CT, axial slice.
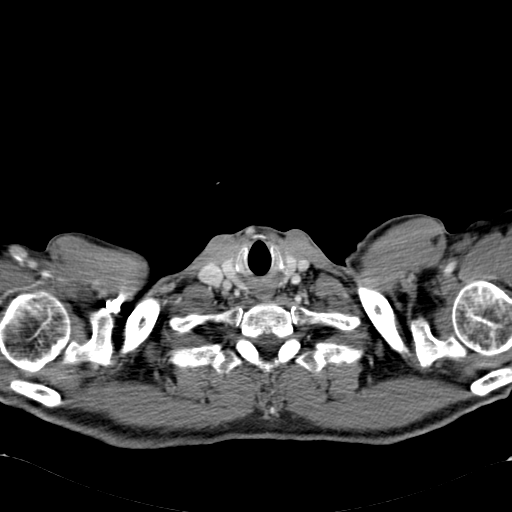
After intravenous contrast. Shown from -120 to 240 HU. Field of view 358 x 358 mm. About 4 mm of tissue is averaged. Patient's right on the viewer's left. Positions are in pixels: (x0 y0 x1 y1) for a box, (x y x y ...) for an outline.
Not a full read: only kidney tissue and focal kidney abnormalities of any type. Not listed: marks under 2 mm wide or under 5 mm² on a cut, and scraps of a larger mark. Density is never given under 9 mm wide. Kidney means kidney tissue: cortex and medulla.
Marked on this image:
The slice lies above the level of the kidney, by about 28 cm; no kidney tissue is cut.